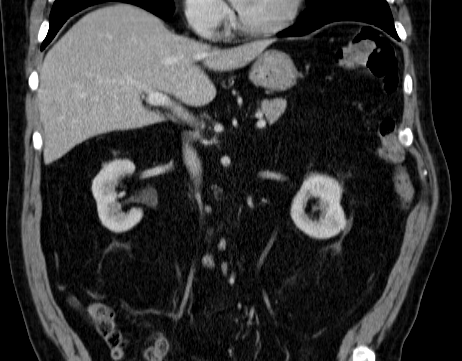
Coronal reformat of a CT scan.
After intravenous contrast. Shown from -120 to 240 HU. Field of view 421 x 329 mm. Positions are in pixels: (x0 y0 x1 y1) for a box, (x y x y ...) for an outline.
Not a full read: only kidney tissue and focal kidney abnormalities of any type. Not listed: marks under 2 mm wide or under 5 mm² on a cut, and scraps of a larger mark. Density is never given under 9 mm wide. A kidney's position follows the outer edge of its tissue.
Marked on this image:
Right kidney tissue: outline (121 159 128 159 133 162 134 172 130 175 124 175 122 179 114 186 117 200 121 204 120 211 122 213 127 213 133 209 141 209 143 212 141 220 132 229 122 233 116 233 106 228 100 220 97 209 97 203 92 193 92 182 95 176 103 167 113 161). Left kidney tissue: outline (314 173 321 173 330 176 340 186 341 190 341 208 346 219 346 225 343 231 329 239 318 240 308 236 298 229 291 217 291 204 295 194 302 188 305 178 308 175).
No focal abnormality is marked in either kidney on this image.